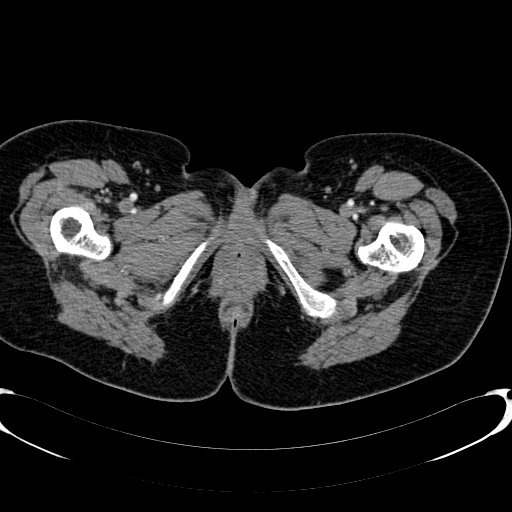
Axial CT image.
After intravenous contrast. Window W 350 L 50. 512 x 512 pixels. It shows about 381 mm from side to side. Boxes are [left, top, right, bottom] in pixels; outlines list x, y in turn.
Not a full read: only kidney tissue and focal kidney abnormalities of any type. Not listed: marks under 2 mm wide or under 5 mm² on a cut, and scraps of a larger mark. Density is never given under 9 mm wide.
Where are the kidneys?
This slice is about 22 cm below the level of the kidneys and shows no kidney.
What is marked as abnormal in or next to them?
None.